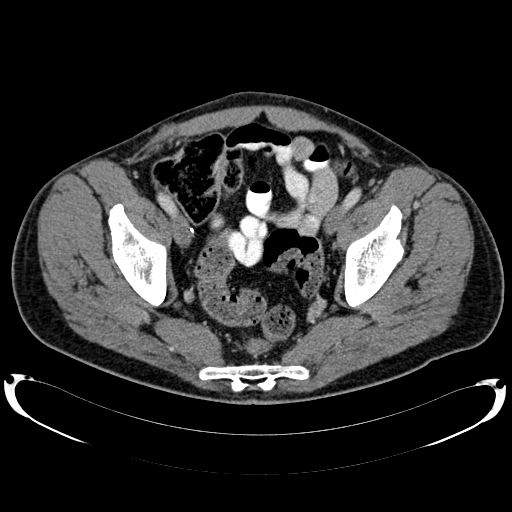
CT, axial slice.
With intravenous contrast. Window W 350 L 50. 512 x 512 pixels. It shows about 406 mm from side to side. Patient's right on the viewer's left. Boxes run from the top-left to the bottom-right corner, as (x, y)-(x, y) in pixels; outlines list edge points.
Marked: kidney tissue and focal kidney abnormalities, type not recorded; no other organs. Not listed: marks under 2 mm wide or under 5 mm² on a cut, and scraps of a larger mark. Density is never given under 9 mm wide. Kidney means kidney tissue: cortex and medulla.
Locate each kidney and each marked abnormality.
The slice lies below the level of the kidneys, by about 14 cm; no kidney tissue is cut.